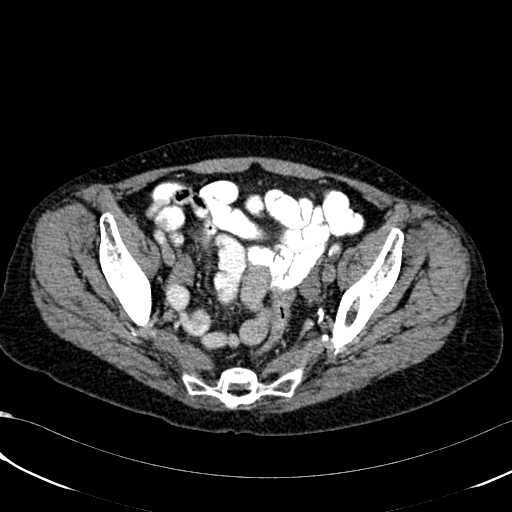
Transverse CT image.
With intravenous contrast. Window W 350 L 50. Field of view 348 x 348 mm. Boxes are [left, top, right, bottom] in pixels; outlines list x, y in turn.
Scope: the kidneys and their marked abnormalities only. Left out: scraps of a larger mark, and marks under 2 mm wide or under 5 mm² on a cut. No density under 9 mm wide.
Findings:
This slice is about 11 cm below the level of the kidneys and shows no kidney.